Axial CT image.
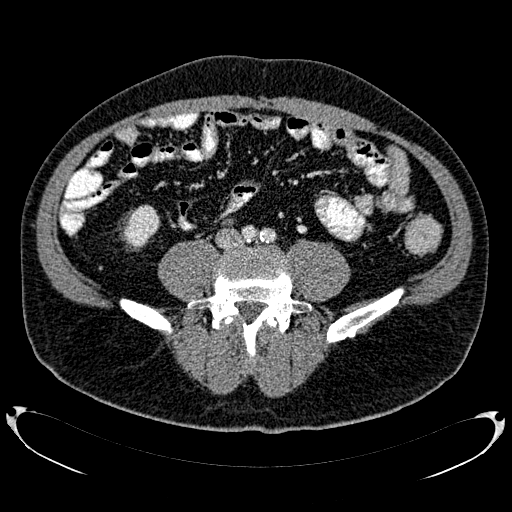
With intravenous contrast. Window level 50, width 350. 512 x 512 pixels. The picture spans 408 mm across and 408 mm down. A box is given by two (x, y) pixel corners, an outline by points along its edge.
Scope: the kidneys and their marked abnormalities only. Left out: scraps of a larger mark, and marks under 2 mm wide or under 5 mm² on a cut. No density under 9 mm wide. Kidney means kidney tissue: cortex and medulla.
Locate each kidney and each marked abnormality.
Right kidney tissue: (122, 205)-(161, 249), cut through its lower pole. No left kidney on this image.
No focal abnormality is marked in the right kidney on this image.